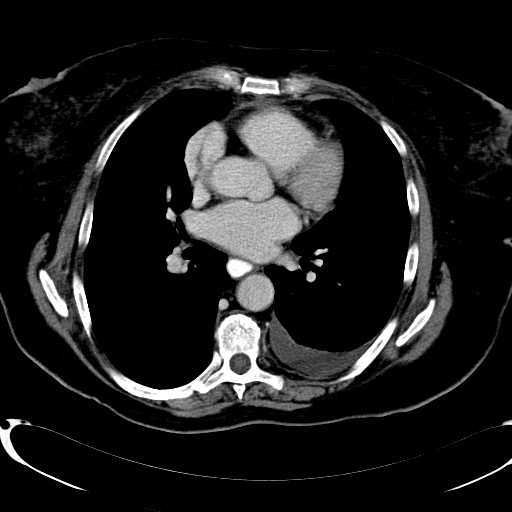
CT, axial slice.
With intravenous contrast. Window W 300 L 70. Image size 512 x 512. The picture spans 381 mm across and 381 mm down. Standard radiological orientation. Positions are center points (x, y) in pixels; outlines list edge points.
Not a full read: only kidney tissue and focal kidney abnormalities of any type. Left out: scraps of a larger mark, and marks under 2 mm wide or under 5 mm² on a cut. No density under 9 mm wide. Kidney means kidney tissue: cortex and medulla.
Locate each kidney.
The slice lies above the level of the kidneys, by about 11 cm; no kidney tissue is cut.
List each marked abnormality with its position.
None.